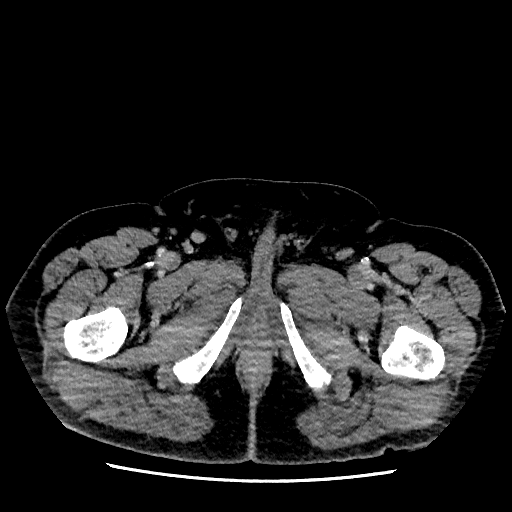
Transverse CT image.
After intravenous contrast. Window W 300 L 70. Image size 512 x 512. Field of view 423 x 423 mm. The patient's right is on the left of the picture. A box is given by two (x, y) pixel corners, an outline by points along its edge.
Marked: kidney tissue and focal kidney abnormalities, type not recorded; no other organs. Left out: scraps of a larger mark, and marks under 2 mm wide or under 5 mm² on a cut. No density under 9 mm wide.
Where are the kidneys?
This slice is roughly 20 cm below the level of the kidneys and shows no kidney.
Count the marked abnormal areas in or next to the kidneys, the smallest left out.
None.